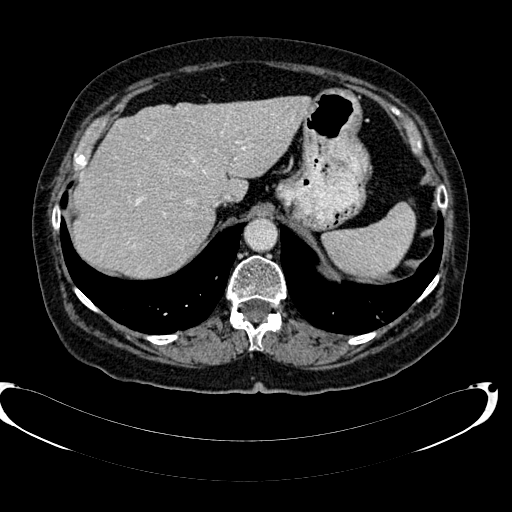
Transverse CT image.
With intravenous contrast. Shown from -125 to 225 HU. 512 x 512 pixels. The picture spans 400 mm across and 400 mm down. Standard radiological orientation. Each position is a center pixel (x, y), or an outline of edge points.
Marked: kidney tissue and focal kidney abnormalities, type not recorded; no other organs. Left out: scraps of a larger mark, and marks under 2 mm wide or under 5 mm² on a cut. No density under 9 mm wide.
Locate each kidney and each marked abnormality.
This slice is roughly 3 cm above the level of the kidneys and shows no kidney.